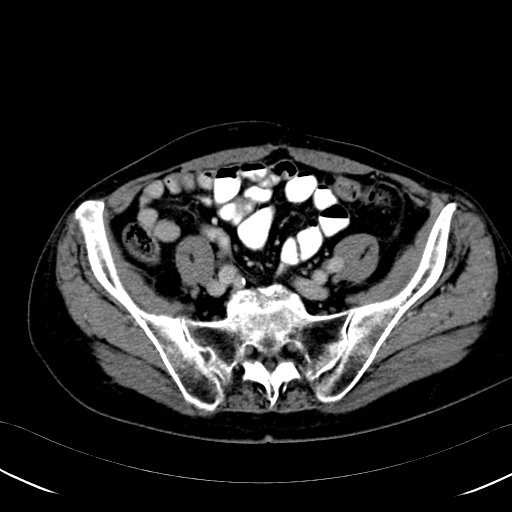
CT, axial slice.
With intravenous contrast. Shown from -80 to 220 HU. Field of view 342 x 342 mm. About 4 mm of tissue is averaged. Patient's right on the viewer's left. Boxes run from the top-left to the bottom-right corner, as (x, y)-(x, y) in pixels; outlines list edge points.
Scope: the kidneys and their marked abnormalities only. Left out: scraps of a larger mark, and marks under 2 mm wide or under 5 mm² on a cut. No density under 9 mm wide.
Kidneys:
The slice lies below the level of the kidneys, by roughly 6 cm; no kidney tissue is cut.